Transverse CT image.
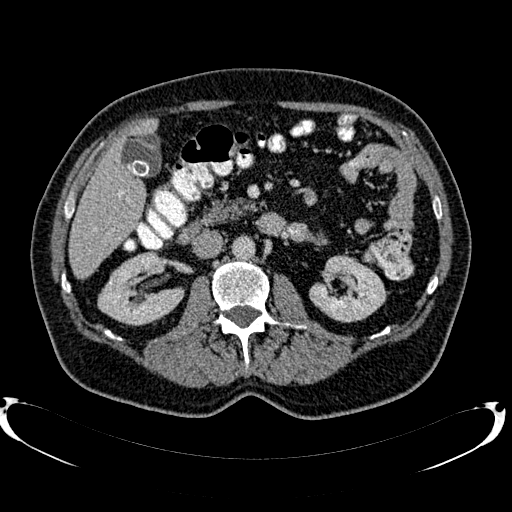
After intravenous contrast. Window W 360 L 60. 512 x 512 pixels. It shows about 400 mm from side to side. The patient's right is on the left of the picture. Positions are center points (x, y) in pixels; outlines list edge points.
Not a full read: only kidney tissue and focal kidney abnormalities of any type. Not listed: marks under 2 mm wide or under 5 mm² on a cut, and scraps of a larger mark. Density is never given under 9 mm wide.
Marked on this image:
Right kidney tissue: outline (147, 252) (155, 252) (158, 254) (159, 267) (156, 266) (156, 268) (151, 268) (147, 273) (146, 271) (142, 271) (137, 275) (136, 279) (129, 281) (127, 292) (134, 304) (141, 305) (152, 294) (164, 291) (165, 289) (182, 288) (183, 297) (180, 299) (177, 306) (172, 311) (170, 311) (168, 314) (161, 317) (160, 319) (151, 321) (147, 324) (124, 324) (107, 315) (99, 307) (97, 308) (97, 301) (100, 297) (102, 289) (108, 283) (111, 274) (119, 266) (121, 266) (124, 262) (132, 259) (133, 257) (139, 256), cut through its interpolar region. Left kidney tissue: outline (333, 256) (348, 257) (349, 259) (356, 261) (359, 264) (371, 269) (382, 279) (385, 291) (385, 301) (381, 307) (374, 311) (368, 318) (352, 321) (351, 323) (343, 323) (342, 321) (335, 320) (332, 317) (326, 315) (311, 300) (311, 288) (317, 283) (323, 283) (328, 288) (330, 295) (337, 298) (338, 300) (344, 297) (354, 298) (359, 291) (360, 285) (352, 275) (336, 274) (334, 277) (323, 275) (326, 262).
No abnormality is recorded in the right kidney on this cut.